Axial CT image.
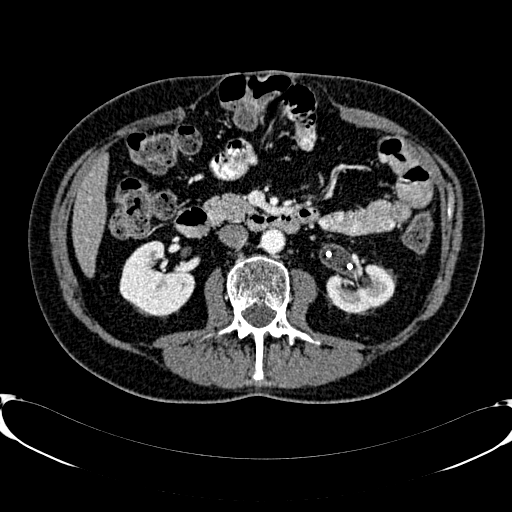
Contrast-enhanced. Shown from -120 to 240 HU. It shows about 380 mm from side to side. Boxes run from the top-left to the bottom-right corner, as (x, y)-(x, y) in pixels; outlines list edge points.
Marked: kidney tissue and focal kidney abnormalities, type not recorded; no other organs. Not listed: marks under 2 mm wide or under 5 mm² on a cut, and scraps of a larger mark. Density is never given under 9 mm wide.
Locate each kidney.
Right kidney tissue: (118, 239)-(196, 317), at the level of its middle third. The left renal parenchyma is at (325, 262)-(397, 315).
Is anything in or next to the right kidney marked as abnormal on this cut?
No. No lesion is recorded in the right kidney on this cut.
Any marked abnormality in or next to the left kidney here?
No. No focal abnormality is marked in the left kidney on this image.